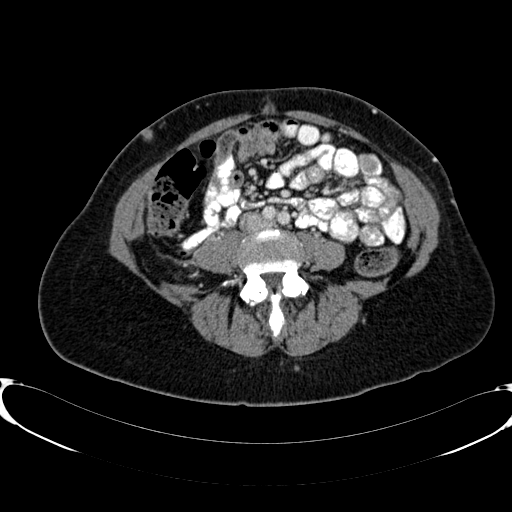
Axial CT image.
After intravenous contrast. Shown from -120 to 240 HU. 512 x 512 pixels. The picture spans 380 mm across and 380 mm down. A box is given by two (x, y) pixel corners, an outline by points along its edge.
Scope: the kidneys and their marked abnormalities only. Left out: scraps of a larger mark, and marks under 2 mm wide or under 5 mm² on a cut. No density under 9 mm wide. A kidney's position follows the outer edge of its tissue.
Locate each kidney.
No kidney is on this slice, which lies about 3 cm below the level of the kidneys.
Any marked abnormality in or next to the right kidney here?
No.
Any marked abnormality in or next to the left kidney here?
No.